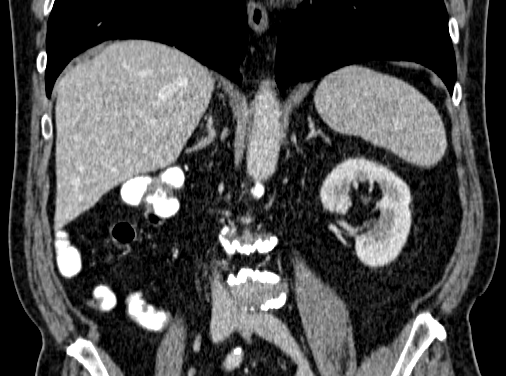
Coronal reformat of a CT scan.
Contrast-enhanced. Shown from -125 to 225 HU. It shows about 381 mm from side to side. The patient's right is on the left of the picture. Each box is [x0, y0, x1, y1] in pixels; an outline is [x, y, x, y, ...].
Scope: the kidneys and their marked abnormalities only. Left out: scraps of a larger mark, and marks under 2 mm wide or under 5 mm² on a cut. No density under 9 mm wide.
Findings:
The right kidney is absent. Left kidney [318, 155, 414, 271].